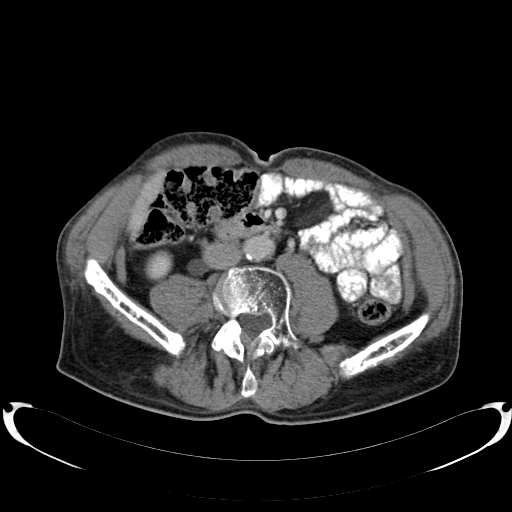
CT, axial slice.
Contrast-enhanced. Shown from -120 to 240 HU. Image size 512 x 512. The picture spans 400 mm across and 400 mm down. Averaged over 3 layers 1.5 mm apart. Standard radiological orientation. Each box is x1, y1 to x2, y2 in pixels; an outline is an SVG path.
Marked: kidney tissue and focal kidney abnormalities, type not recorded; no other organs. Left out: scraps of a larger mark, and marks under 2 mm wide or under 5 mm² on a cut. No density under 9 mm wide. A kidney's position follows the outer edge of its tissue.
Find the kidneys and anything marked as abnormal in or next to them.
Right kidney x1=145 y1=249 x2=174 y2=281, at the level of its lower pole. No left kidney on this image.
The right kidney shows no marked focal lesion here.